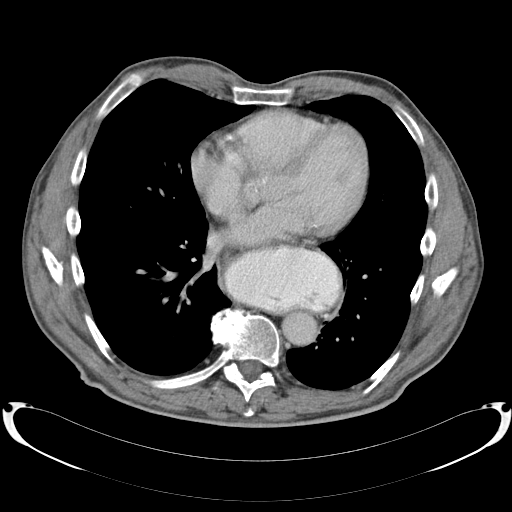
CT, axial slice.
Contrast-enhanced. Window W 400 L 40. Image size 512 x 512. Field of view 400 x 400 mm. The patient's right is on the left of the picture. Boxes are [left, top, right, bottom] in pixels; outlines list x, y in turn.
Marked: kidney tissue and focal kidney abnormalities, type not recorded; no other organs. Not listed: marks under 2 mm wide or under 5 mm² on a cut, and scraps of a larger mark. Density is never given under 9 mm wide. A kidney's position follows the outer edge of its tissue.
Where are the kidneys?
No kidney is on this slice, which lies roughly 4 cm above the level of the kidneys.
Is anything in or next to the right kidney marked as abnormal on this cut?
No.
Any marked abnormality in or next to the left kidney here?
No.